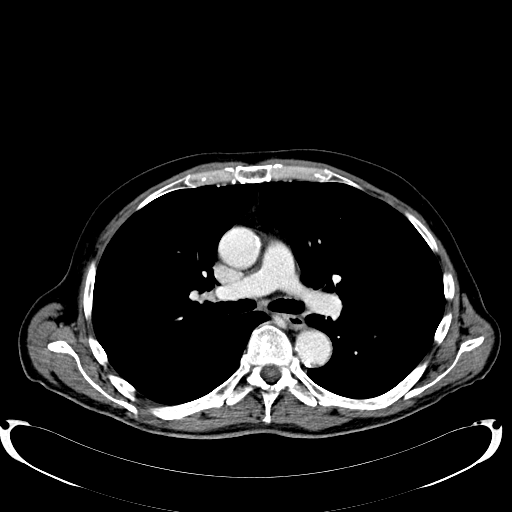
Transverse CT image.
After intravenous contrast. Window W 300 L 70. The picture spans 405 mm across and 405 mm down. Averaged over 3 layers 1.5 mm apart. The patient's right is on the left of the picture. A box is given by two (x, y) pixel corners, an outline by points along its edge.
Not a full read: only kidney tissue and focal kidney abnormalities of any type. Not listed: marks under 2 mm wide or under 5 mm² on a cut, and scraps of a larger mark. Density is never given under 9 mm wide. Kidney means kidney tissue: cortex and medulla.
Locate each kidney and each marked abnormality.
The slice lies above the level of the kidney, by roughly 18 cm; no kidney tissue is cut.